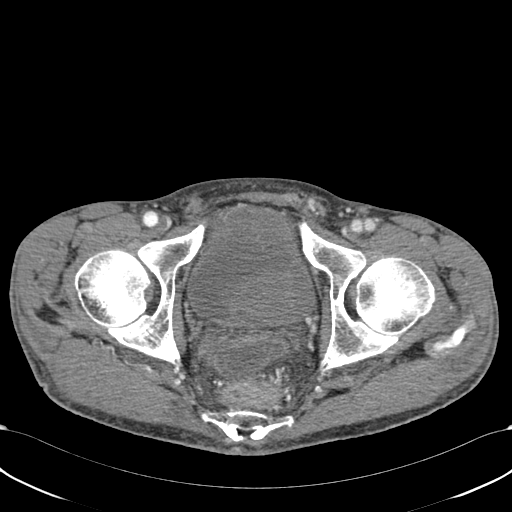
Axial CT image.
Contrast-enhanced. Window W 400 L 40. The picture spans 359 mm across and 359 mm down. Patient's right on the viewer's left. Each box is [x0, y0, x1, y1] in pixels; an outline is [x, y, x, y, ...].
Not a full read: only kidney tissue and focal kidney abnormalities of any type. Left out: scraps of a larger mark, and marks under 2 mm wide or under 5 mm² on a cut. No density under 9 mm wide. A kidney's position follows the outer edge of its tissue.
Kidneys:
The slice lies below the level of the kidney, by roughly 15 cm; no kidney tissue is cut.